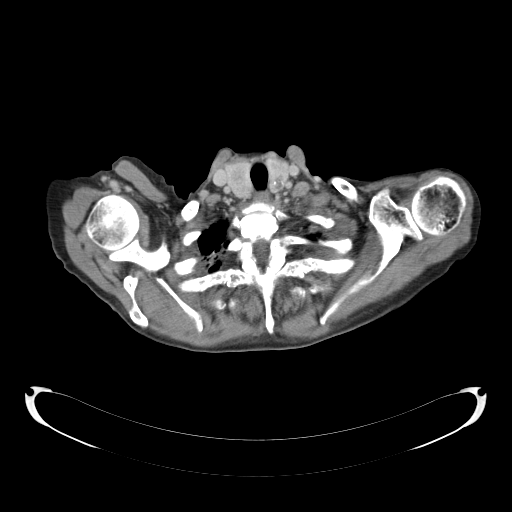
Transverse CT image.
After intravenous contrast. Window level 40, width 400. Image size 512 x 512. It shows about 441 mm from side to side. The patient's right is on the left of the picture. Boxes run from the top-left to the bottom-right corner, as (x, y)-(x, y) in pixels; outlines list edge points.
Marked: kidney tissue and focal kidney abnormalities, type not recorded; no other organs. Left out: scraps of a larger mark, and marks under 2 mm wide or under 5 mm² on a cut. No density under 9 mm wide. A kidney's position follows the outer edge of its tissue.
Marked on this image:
The slice lies above the level of the kidneys, by about 22 cm; no kidney tissue is cut.